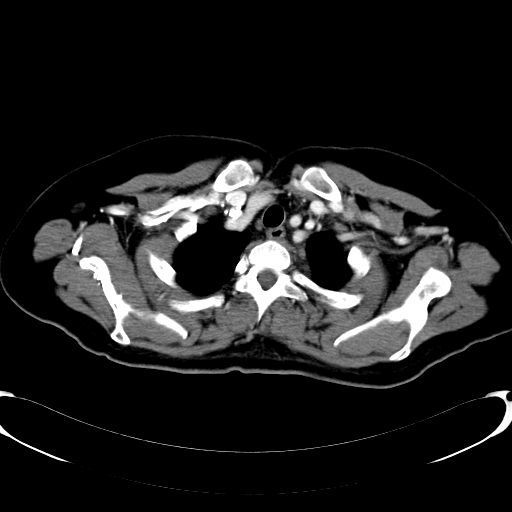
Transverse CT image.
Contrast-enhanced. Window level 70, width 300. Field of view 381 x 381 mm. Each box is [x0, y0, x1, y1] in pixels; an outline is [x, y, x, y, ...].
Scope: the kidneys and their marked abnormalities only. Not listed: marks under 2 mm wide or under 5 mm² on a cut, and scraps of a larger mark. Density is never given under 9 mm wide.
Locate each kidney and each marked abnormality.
This slice is roughly 19 cm above the level of the kidneys and shows no kidney.